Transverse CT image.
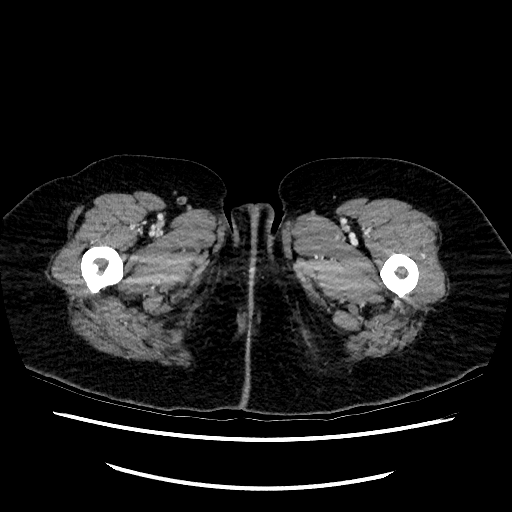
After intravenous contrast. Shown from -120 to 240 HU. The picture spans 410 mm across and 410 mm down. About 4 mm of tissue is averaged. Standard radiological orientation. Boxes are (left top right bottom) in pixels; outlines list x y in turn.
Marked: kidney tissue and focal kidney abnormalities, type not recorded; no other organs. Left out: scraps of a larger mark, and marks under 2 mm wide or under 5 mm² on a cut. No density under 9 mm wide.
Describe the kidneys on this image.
No kidney is on this slice, which lies roughly 21 cm below the level of the kidneys.